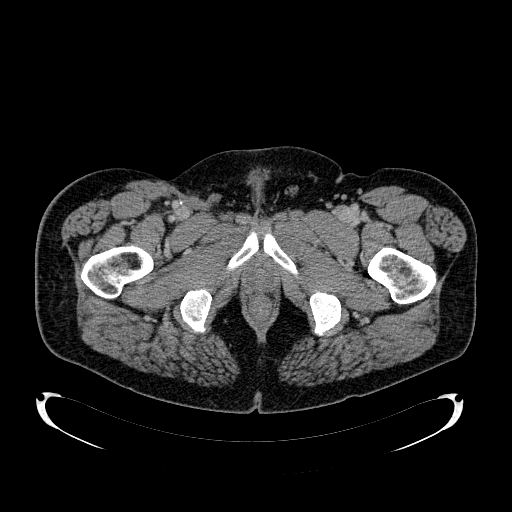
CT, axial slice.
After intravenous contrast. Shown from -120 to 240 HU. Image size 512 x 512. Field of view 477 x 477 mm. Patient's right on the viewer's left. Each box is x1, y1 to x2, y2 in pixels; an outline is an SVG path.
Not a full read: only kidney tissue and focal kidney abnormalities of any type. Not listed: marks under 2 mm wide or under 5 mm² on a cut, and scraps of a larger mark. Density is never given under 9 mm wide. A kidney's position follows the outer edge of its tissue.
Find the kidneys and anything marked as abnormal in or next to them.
This slice is roughly 24 cm below the level of the kidneys and shows no kidney.